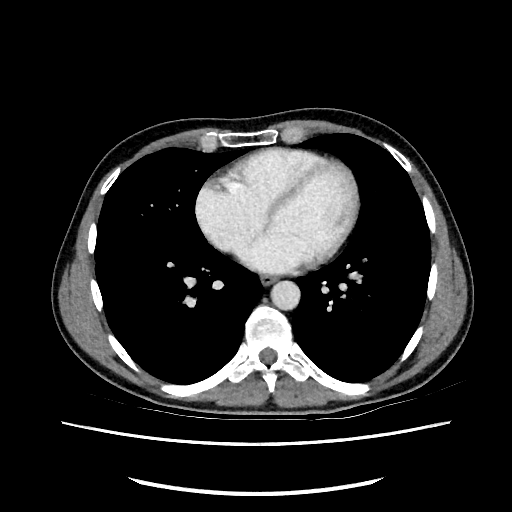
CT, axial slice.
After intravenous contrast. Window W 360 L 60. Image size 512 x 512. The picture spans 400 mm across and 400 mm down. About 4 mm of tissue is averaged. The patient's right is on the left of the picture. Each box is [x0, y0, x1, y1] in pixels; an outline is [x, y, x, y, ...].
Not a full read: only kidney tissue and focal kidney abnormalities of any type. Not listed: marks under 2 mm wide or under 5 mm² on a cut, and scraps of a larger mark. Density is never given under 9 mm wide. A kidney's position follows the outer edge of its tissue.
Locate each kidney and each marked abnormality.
The slice lies above the level of the kidneys, by roughly 11 cm; no kidney tissue is cut.